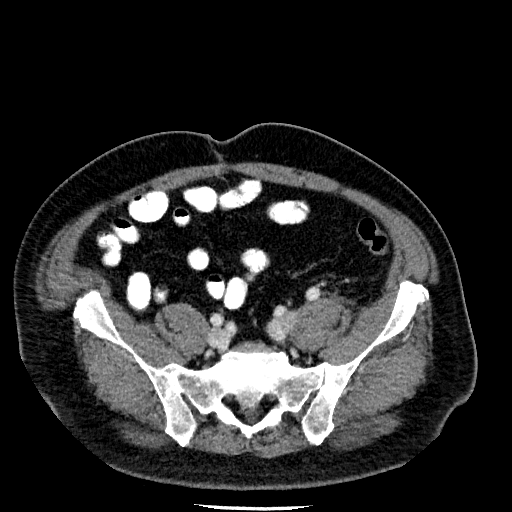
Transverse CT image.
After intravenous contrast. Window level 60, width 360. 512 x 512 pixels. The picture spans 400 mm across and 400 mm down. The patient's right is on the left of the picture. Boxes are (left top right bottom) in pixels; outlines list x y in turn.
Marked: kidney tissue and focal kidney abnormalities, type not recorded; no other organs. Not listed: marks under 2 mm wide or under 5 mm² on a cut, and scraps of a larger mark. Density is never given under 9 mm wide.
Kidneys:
No kidney is on this slice, which lies about 6 cm below the level of the kidney.